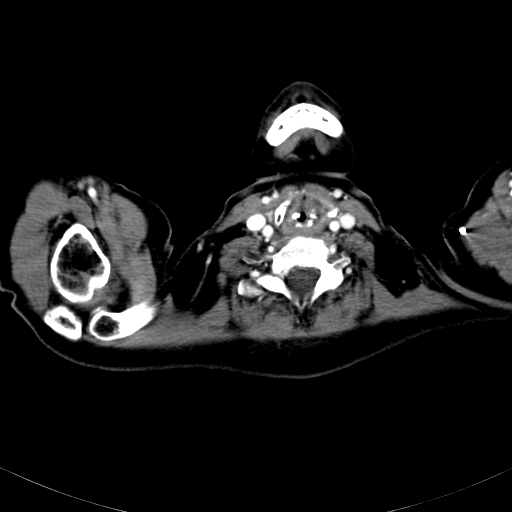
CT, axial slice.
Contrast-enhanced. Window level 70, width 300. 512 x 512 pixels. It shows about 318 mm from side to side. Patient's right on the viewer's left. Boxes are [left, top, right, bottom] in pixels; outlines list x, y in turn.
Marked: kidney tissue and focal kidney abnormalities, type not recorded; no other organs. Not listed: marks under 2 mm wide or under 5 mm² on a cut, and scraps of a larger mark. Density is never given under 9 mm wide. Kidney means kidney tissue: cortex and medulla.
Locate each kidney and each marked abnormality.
No kidney is on this slice, which lies about 27 cm above the level of the kidneys.